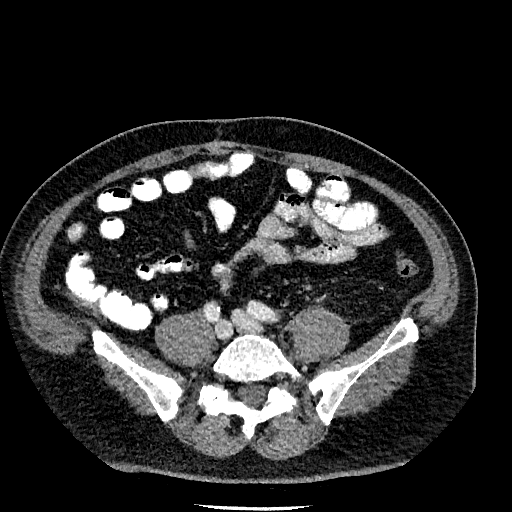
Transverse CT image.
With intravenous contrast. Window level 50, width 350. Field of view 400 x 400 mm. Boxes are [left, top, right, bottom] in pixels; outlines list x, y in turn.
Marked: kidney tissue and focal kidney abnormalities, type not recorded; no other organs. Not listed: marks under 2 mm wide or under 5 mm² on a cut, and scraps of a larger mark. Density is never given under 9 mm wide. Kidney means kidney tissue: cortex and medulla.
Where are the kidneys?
No kidney is on this slice, which lies about 3 cm below the level of the kidney.
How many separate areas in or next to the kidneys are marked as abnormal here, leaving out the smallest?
None.